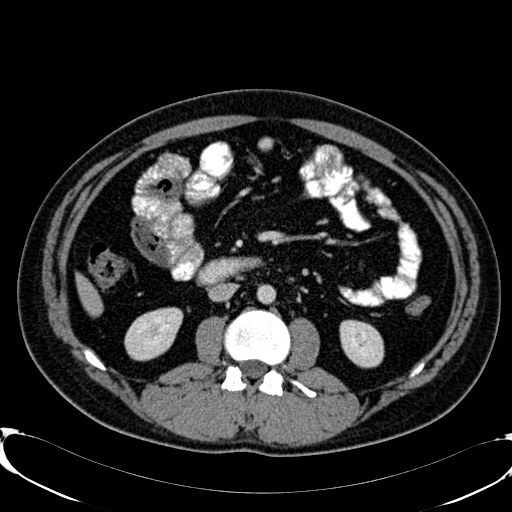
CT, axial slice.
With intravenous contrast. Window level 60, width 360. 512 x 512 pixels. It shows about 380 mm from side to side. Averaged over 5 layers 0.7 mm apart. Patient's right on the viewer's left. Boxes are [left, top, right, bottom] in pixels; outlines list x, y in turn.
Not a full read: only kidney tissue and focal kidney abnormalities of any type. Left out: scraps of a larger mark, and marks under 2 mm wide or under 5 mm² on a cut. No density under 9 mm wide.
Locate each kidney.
Right kidney [123, 306, 184, 362], at the level of its lower pole. Left kidney tissue: [338, 318, 386, 369], cut through its lower pole.
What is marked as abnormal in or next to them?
No focal abnormality is marked in either kidney on this image.